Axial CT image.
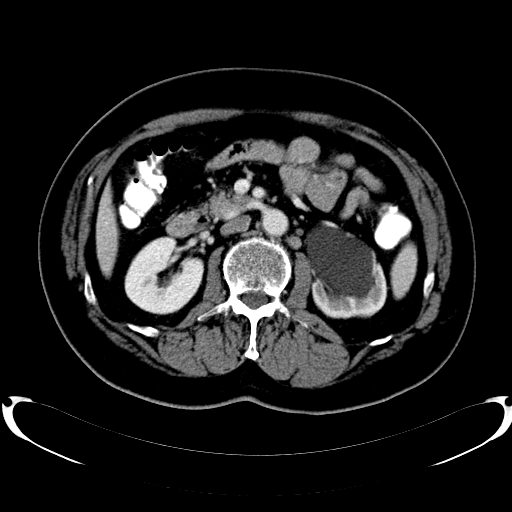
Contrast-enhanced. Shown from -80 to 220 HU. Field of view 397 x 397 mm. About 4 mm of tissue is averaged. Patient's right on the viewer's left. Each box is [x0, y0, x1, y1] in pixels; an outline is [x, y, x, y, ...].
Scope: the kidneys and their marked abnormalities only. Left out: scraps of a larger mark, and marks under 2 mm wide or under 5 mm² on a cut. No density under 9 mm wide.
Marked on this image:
The right renal parenchyma is at [123, 235, 206, 316], cut through its middle third. Left kidney [311, 261, 389, 320], cut through its middle third.
No focal abnormality is marked in either kidney on this image.